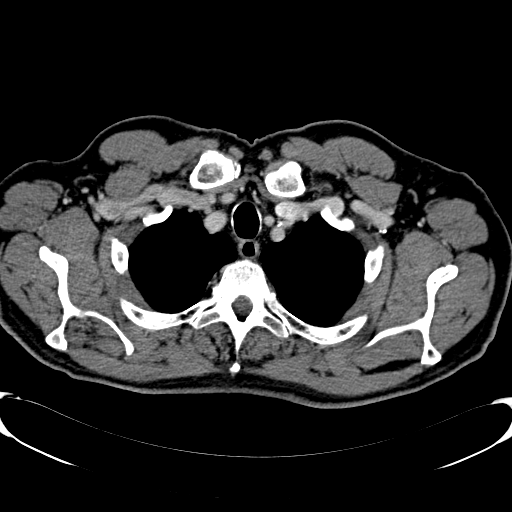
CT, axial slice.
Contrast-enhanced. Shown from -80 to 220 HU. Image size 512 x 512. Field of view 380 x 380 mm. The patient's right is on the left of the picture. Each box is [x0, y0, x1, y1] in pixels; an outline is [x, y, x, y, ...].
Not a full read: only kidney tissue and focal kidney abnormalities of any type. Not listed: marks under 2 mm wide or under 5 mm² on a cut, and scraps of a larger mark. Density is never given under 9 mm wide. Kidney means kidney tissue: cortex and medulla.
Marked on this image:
No kidney is on this slice, which lies roughly 25 cm above the level of the kidneys.